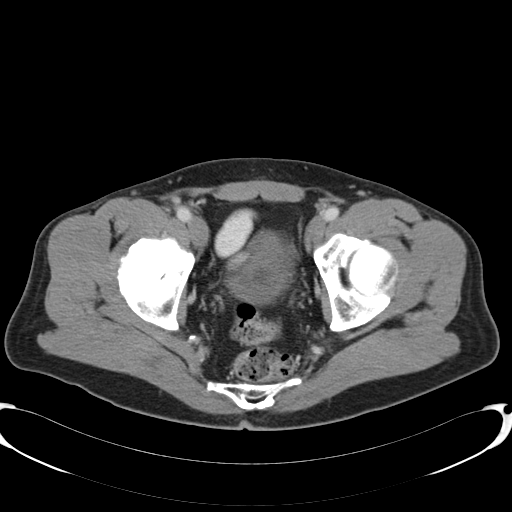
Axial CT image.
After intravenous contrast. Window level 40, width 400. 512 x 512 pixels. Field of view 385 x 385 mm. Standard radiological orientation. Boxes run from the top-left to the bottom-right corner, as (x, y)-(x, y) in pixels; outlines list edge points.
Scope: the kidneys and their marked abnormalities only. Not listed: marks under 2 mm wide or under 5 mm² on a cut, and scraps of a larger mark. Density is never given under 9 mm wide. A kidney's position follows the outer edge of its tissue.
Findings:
No kidney is on this slice, which lies about 14 cm below the level of the kidneys.